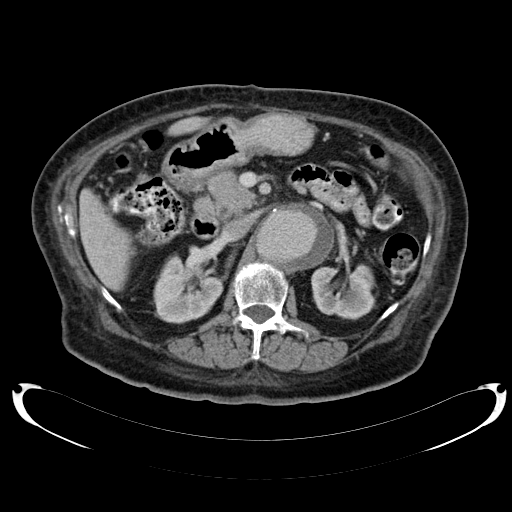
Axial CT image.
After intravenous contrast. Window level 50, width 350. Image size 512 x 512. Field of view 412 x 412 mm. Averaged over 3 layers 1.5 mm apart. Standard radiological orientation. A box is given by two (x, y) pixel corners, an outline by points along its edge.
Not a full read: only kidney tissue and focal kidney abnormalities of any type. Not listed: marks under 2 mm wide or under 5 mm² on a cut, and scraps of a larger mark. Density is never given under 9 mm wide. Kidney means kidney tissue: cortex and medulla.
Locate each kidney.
The right renal parenchyma is at (152, 254)-(225, 324). Left kidney tissue: (310, 263)-(376, 321).
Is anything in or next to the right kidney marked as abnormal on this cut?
Yes. Right renal lesion, at (174, 270)-(180, 275); smaller than 5 mm in this plane.
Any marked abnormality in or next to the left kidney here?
Yes. Left renal lesion, at (362, 274)-(369, 280); only its edge is cut here.